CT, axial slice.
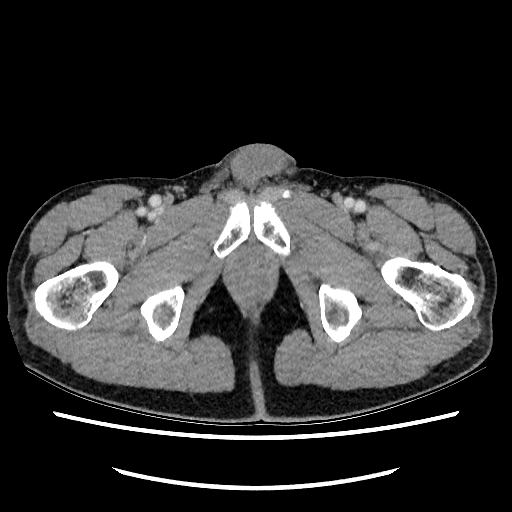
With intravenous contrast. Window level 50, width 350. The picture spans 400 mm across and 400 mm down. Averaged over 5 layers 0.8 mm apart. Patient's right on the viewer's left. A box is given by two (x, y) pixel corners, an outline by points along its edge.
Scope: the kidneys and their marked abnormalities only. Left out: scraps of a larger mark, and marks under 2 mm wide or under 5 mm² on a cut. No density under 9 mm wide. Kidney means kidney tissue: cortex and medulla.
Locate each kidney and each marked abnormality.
This slice is roughly 23 cm below the level of the kidneys and shows no kidney.